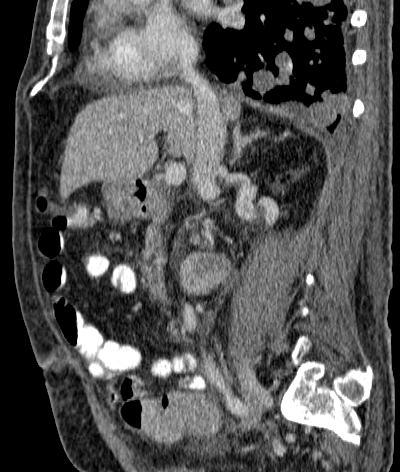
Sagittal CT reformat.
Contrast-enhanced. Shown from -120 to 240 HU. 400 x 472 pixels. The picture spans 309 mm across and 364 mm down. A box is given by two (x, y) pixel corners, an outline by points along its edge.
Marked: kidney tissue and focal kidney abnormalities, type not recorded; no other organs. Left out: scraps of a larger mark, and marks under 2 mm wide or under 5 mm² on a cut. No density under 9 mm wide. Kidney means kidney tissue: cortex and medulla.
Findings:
Right kidney tissue: (175, 253)-(205, 272).
The right kidney has a focal abnormality of 4.6 x 3.2 cm, outline (197, 251) (205, 251) (208, 255) (213, 255) (221, 259) (235, 259) (231, 262) (231, 263) (234, 265) (231, 270) (227, 270) (225, 272) (226, 276) (232, 278) (220, 280) (218, 283) (218, 288) (212, 292) (209, 292) (205, 296) (185, 293) (186, 287) (182, 282) (185, 281) (184, 278) (186, 277) (181, 276) (180, 271) (186, 265) (185, 263) (191, 262) (195, 259) (200, 259) (202, 257); average density 70 HU, above the adjacent parenchyma (40 HU).